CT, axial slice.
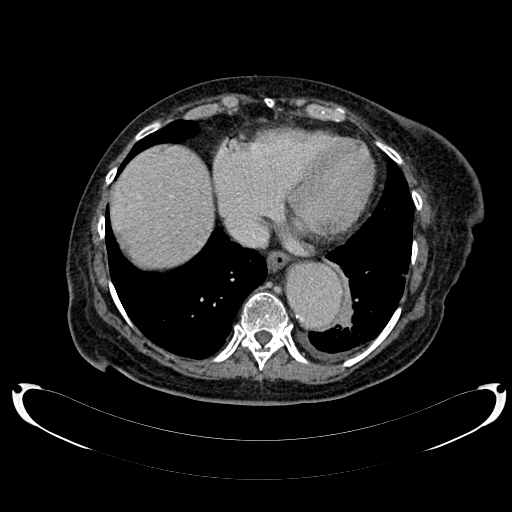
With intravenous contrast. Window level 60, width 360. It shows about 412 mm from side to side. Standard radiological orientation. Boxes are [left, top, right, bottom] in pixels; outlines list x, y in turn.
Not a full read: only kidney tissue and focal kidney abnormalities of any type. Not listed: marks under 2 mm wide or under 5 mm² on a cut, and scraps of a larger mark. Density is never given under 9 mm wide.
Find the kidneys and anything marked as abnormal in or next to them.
No kidney is on this slice, which lies roughly 7 cm above the level of the kidneys.